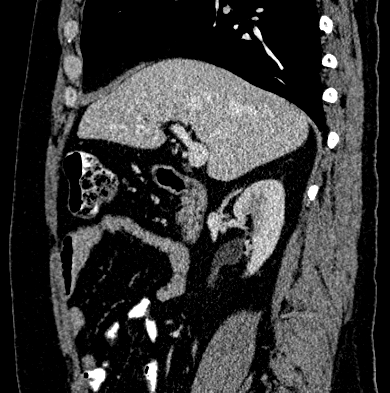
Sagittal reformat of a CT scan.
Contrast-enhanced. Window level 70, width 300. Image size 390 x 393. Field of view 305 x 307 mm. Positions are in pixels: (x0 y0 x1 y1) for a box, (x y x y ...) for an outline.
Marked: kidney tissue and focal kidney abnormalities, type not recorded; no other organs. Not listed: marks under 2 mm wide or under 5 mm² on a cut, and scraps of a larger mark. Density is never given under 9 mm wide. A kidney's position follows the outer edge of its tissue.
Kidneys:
Right kidney tissue: (231 177 286 273).
No focal abnormality is marked in the right kidney on this image.